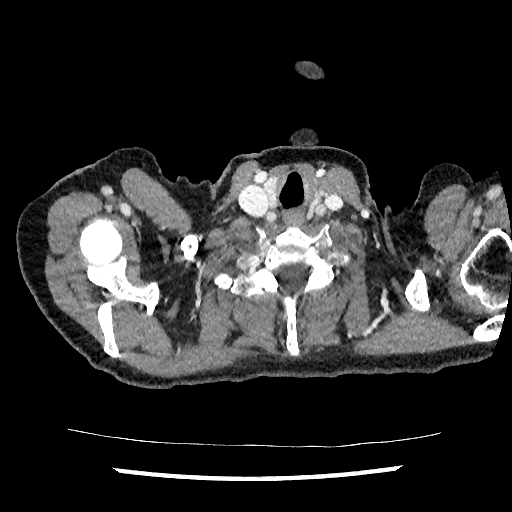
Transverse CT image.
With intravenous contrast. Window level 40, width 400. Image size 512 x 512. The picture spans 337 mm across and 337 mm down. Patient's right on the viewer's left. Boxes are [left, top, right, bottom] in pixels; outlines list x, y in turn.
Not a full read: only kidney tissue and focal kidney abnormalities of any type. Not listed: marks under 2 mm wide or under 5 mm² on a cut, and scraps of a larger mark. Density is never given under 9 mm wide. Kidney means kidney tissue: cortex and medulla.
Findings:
No kidney is on this slice, which lies about 28 cm above the level of the kidneys.